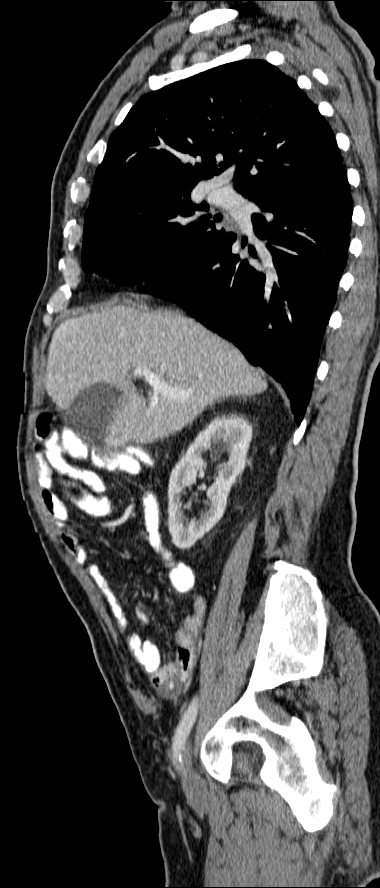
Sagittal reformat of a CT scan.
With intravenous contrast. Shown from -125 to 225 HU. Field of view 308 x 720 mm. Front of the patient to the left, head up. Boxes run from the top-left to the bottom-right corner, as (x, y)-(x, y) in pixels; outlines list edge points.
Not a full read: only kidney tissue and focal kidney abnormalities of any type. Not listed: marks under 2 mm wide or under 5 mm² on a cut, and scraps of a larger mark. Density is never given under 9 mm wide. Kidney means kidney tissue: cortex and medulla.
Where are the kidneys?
Right kidney tissue: (166, 412)-(255, 552).
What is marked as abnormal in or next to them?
No focal abnormality is marked in the right kidney on this image.